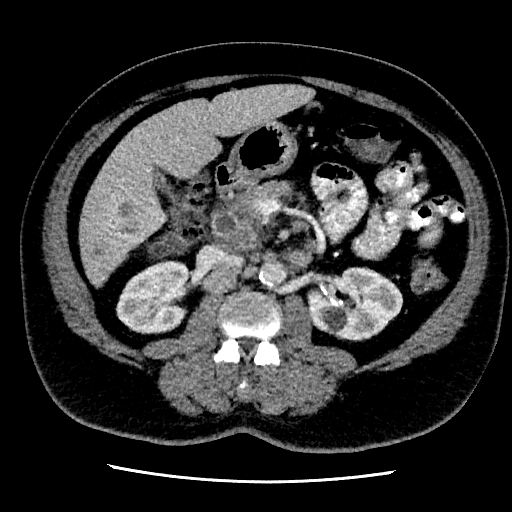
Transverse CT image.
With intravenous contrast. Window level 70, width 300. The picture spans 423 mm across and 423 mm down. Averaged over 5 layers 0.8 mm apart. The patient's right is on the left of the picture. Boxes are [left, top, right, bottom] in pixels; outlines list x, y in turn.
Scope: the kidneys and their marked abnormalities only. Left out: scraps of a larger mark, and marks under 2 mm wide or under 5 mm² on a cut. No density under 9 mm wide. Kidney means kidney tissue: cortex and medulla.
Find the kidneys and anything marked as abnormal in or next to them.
The right renal parenchyma is at [115, 260, 190, 336], at the level of its middle third. Left kidney tissue: in two parts, outline [313, 291, 322, 292, 326, 299, 331, 303, 338, 305, 339, 308, 338, 309, 334, 308, 332, 310, 328, 310, 325, 313, 327, 315, 323, 318, 324, 321, 329, 325, 329, 328, 331, 330, 333, 330, 334, 334, 318, 328, 313, 320, 311, 305, 309, 302, 309, 295] and outline [356, 267, 366, 268, 386, 277, 397, 286, 403, 296, 403, 307, 398, 316, 379, 334, 375, 335, 372, 338, 363, 340, 344, 339, 335, 335, 346, 323, 346, 314, 341, 307, 349, 307, 352, 310, 356, 310, 363, 303, 362, 297, 360, 295, 351, 294, 343, 280, 344, 272, 346, 270]; the slice crosses its middle third.
- Abnormality of the left kidney, posteromedial part, 21 x 19 mm, outline [333, 308, 335, 309, 340, 308, 344, 310, 346, 313, 346, 324, 342, 329, 335, 333, 332, 330, 329, 329, 329, 326, 324, 322, 323, 317, 327, 314, 325, 312, 327, 310, 331, 310]; about 15 HU inside, lower than the kidney tissue beside it (about 140 HU).
No abnormality is recorded in the right kidney on this cut.